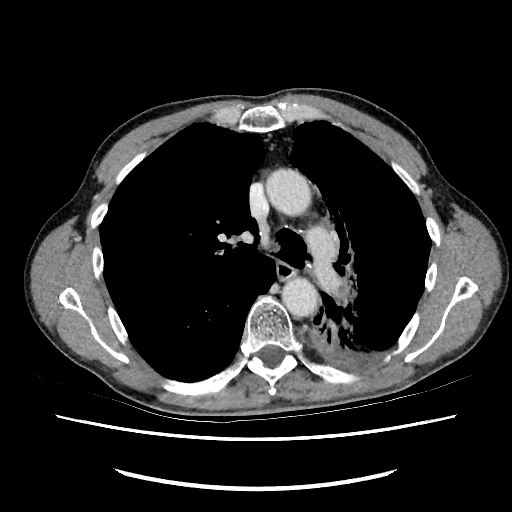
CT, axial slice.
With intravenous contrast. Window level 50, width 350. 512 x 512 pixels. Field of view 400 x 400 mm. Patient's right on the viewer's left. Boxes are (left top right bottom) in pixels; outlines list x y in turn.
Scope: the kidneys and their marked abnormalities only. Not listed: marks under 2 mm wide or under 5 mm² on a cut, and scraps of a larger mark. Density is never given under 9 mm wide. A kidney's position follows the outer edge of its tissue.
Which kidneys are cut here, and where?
No kidney is on this slice, which lies about 17 cm above the level of the kidneys.
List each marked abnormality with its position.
None.